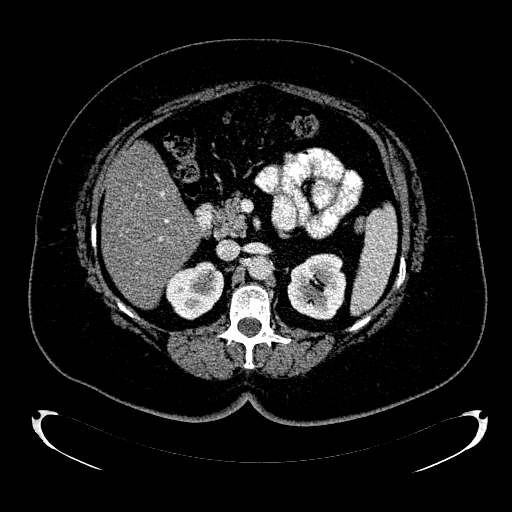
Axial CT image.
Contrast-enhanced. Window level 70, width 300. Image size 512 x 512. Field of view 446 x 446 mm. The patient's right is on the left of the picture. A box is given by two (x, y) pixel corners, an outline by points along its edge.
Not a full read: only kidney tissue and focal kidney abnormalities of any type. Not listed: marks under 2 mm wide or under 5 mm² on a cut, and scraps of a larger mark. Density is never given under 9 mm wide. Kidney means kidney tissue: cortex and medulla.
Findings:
Right kidney tissue: outline (201, 263) (210, 263) (214, 265) (218, 271) (222, 273) (224, 280) (222, 295) (208, 311) (206, 311) (200, 316) (197, 316) (192, 320) (187, 320) (180, 316) (174, 310) (168, 298) (168, 286) (170, 280) (178, 272) (193, 269); the slice crosses its upper third. Left kidney tissue: outline (321, 254) (338, 256) (341, 259) (341, 271) (343, 273) (344, 279) (346, 280) (346, 288) (344, 289) (343, 301) (340, 308) (336, 311) (334, 317) (331, 319) (323, 320) (304, 315) (303, 313) (298, 312) (294, 309) (292, 304) (290, 303) (287, 292) (287, 286) (292, 281) (292, 271) (295, 267) (302, 264) (310, 257), at the level of its upper third.
No focal abnormality is marked in the right kidney on this image.